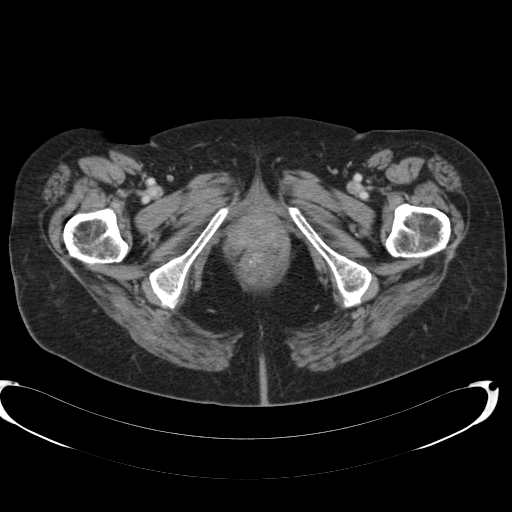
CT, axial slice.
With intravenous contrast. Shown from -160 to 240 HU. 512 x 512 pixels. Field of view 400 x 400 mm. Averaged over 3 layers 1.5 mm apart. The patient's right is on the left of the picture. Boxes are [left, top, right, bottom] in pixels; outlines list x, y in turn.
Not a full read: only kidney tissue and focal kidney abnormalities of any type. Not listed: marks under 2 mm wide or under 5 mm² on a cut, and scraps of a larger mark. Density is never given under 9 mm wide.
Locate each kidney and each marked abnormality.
The slice lies below the level of the kidneys, by about 18 cm; no kidney tissue is cut.